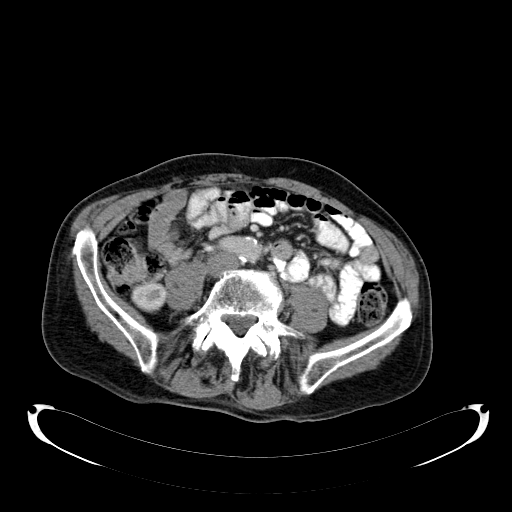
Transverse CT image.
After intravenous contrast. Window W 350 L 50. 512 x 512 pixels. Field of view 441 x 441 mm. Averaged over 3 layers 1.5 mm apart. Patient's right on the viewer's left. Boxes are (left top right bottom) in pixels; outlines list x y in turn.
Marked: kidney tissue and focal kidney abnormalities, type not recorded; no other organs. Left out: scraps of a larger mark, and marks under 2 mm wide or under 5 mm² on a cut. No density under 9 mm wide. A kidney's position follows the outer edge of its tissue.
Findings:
Right kidney tissue: outline (152 281 163 284 167 290 167 297 166 302 163 307 159 310 151 312 145 311 137 307 137 305 132 296 134 295 134 291 137 287 141 286 142 284 144 284 146 282); the slice crosses its lower pole. The left kidney is not seen on this cut.